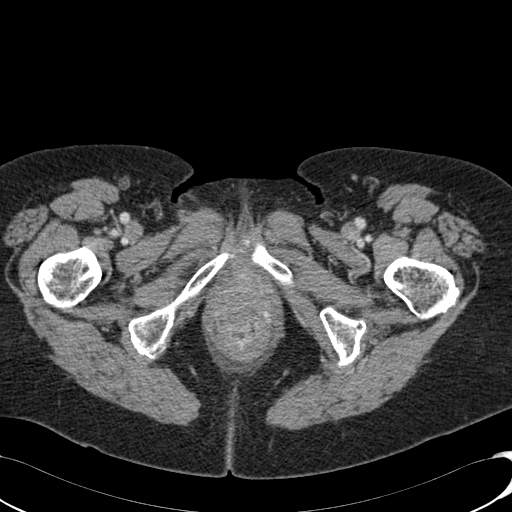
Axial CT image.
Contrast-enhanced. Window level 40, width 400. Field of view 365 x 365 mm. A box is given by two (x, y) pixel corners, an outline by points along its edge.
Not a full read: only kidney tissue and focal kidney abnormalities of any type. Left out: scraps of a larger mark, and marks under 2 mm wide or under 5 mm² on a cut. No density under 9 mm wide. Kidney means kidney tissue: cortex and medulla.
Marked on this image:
The slice lies below the level of the kidneys, by about 18 cm; no kidney tissue is cut.